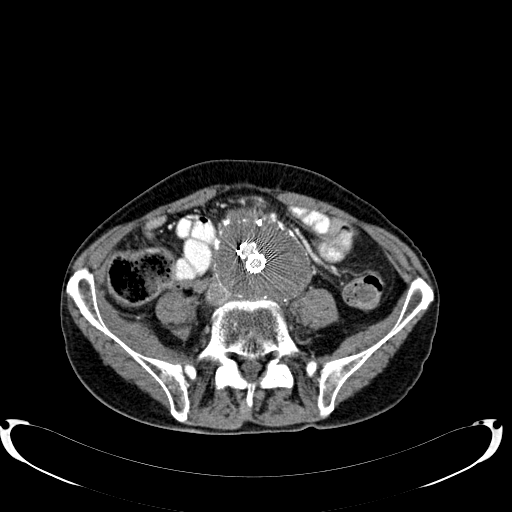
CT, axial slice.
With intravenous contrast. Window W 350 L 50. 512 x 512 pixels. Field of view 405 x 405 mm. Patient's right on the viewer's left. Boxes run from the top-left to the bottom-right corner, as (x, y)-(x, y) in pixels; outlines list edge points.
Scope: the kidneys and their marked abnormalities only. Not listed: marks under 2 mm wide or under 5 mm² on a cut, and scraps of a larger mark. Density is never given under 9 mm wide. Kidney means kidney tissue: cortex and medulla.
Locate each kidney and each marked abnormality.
The slice lies below the level of the kidney, by about 3 cm; no kidney tissue is cut.